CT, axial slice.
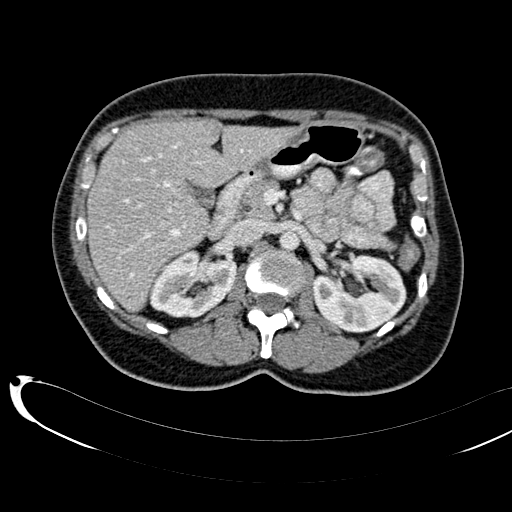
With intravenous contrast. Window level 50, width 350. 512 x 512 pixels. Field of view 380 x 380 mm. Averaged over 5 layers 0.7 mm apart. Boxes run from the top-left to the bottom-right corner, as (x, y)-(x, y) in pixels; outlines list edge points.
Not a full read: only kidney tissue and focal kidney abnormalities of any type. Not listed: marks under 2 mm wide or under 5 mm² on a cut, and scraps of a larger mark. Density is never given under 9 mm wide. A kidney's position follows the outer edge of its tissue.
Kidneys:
Right kidney (149, 250)-(238, 319). Left kidney (311, 254)-(408, 334), cut through its mid portion.
No focal abnormality is recorded in either kidney on this cut.